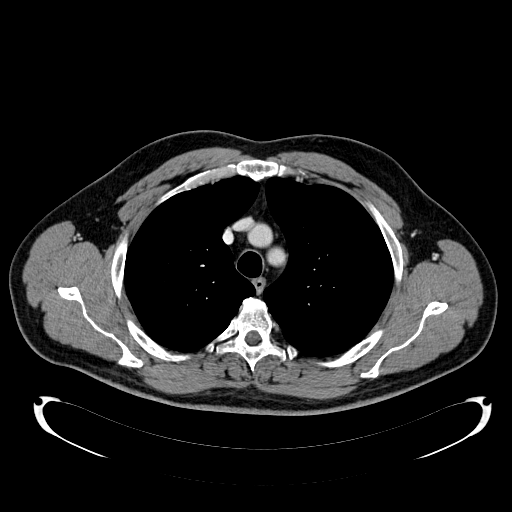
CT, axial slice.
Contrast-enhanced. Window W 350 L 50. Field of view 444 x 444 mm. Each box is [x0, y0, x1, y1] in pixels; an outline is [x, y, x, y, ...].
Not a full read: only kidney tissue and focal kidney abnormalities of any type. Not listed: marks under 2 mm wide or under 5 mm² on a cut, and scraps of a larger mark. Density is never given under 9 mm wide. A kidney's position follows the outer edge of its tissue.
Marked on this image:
No kidney is on this slice, which lies roughly 23 cm above the level of the kidneys.